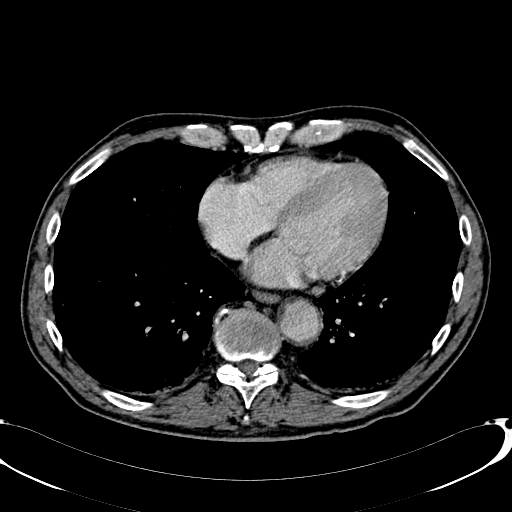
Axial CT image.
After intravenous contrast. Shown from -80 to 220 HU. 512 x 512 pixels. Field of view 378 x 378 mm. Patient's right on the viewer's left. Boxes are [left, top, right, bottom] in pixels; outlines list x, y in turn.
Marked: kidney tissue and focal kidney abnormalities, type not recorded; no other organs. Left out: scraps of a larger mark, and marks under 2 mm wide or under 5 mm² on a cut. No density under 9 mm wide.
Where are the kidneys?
No kidney is on this slice, which lies roughly 9 cm above the level of the kidneys.
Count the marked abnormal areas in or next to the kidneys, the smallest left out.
None.